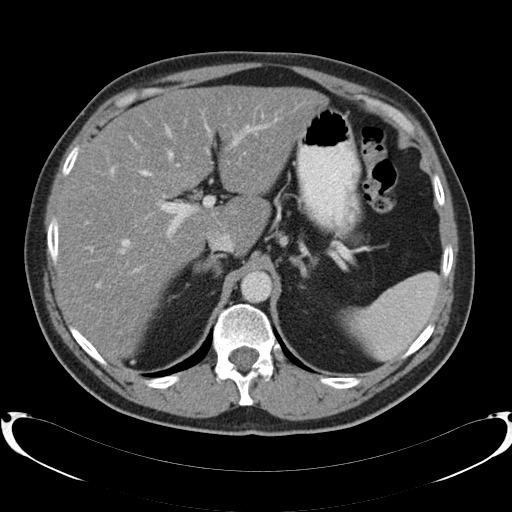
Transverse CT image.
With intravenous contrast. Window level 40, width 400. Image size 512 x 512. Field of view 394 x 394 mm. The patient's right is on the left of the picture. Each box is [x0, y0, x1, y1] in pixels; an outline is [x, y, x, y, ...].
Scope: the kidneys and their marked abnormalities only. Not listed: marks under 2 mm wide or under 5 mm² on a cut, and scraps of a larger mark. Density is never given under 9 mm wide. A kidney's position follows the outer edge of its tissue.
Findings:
This slice is less than 3 cm above the level of the kidneys and shows no kidney.